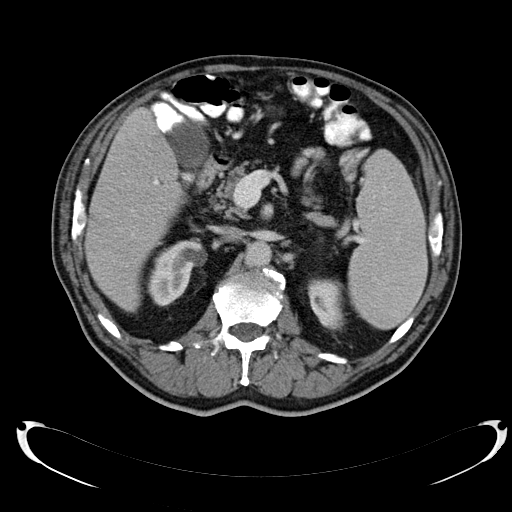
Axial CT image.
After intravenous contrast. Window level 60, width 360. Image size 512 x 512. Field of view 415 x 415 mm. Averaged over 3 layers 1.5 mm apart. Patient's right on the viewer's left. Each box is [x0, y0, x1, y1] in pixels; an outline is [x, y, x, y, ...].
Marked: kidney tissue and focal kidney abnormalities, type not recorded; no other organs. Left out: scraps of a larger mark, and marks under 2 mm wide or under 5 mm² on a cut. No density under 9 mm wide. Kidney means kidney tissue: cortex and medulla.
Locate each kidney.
Right kidney tissue: outline [182, 240, 193, 240, 202, 245, 204, 249, 198, 252, 191, 249, 188, 249, 183, 253, 185, 259, 195, 264, 190, 276, 189, 283, 186, 289, 177, 299, 170, 304, 158, 305, 156, 303, 158, 303, 154, 301, 150, 293, 150, 278, 157, 257, 168, 247], cut through its upper pole. The left renal parenchyma is at [306, 277, 345, 331]; the slice crosses its upper pole.
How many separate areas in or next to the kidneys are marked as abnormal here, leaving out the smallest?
Two.
- The right kidney has an abnormality of 2.0 x 1.6 cm, anteromedial part, at [182, 248, 208, 268]; average density 15 HU, close to water in density.
- 0.5 x 0.4 cm abnormality of the left kidney, medial part, at [314, 296, 320, 304].